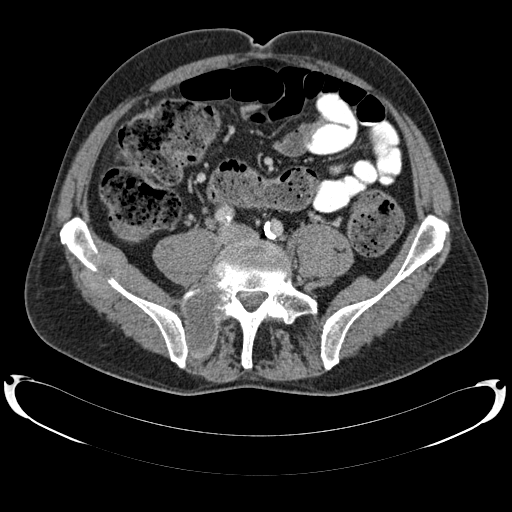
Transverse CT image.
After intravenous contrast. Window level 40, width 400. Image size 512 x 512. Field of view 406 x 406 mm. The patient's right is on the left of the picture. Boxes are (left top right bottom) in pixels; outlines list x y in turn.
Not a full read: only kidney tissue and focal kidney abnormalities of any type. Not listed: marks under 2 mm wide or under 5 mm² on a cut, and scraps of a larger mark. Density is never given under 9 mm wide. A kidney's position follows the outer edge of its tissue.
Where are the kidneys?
This slice is about 4 cm below the level of the kidneys and shows no kidney.
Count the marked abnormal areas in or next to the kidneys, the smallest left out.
None.